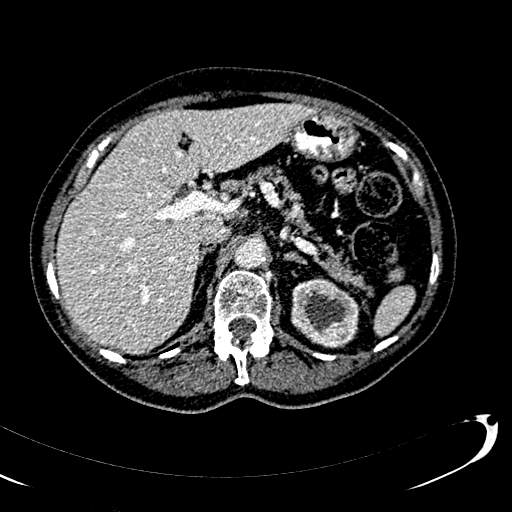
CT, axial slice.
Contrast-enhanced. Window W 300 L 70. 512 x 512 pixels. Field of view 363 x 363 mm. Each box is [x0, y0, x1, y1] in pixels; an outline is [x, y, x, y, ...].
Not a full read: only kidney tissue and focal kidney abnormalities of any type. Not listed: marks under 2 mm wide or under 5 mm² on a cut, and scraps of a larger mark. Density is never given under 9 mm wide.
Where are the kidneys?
The right kidney is not seen on this cut. The left renal parenchyma is at [290, 277, 362, 348], cut through its upper third.
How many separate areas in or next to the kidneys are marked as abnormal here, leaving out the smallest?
None.
The left kidney shows no marked lesion here.